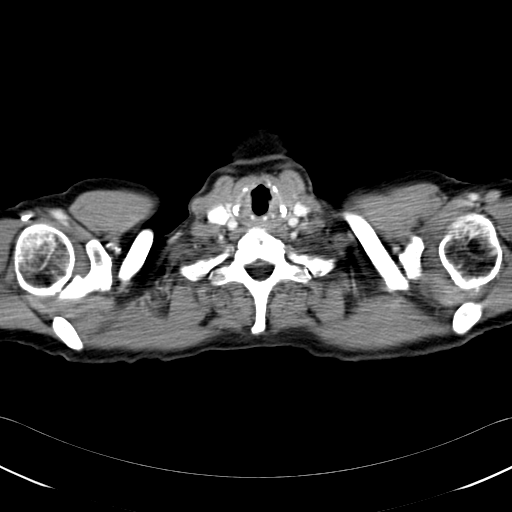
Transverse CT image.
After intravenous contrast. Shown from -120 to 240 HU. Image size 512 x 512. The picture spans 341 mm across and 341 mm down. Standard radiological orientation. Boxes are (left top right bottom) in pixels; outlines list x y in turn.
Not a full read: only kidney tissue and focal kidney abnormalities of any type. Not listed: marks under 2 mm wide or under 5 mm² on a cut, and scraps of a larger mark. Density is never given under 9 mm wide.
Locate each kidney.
This slice is roughly 24 cm above the level of the kidneys and shows no kidney.
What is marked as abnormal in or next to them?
None.